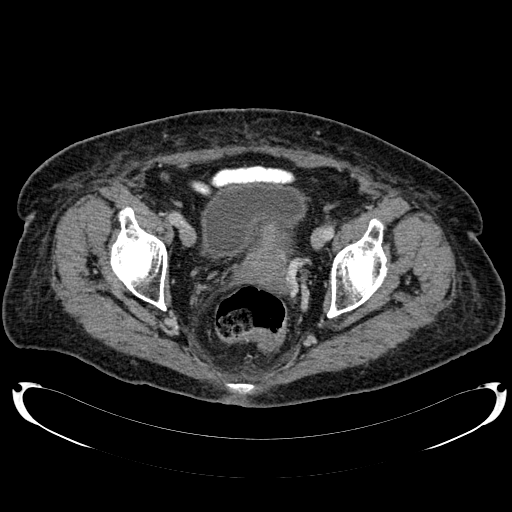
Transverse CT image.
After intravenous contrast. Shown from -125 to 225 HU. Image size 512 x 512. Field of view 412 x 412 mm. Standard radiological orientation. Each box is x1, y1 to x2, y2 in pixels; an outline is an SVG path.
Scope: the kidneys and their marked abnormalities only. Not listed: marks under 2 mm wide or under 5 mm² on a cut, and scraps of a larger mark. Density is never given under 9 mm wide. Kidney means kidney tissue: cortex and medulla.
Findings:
This slice is roughly 13 cm below the level of the kidneys and shows no kidney.